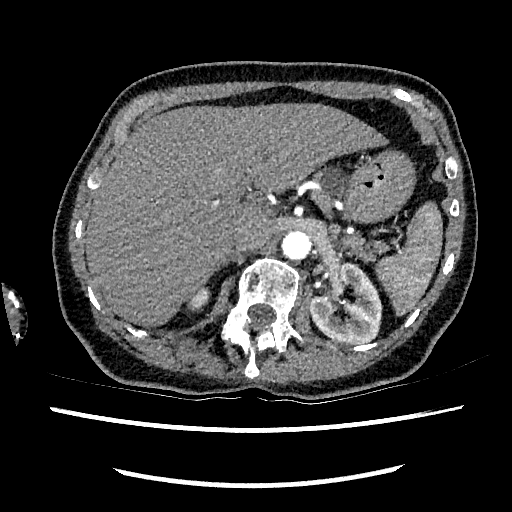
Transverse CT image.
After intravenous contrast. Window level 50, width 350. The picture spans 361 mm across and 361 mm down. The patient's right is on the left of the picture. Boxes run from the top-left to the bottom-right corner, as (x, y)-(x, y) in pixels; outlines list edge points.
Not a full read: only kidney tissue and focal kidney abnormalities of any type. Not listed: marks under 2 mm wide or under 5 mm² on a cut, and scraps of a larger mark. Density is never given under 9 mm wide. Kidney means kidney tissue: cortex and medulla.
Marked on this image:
Right kidney (189, 287)-(211, 311); the slice crosses its upper pole. Left kidney tissue: (308, 261)-(384, 346); the slice crosses its interpolar region.
No focal abnormality is recorded in either kidney on this cut.